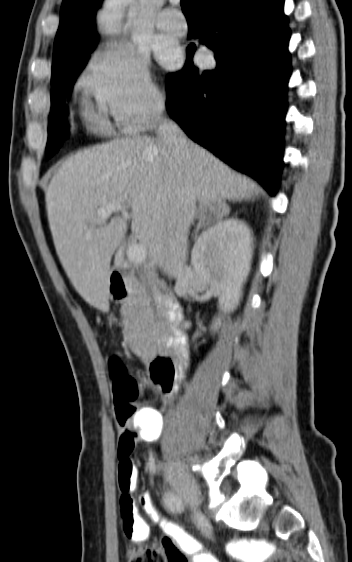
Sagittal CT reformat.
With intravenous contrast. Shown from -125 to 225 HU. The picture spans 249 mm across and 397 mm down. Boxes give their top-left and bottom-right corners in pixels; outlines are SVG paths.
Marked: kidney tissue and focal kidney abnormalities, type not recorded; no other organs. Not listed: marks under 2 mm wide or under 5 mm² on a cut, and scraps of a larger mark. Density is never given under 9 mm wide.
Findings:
Right kidney tissue: x1=190 y1=217 x2=254 y2=335.
No focal lesion is recorded in the right kidney on this cut.